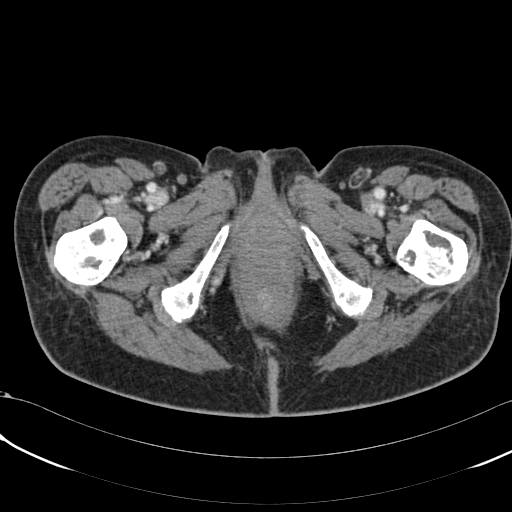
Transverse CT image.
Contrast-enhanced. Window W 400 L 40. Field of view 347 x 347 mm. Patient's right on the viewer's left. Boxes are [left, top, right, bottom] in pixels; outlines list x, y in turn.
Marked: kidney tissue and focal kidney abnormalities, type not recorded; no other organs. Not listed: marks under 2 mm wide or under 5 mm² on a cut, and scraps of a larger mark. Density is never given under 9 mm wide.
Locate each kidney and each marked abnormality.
The slice lies below the level of the kidneys, by roughly 19 cm; no kidney tissue is cut.